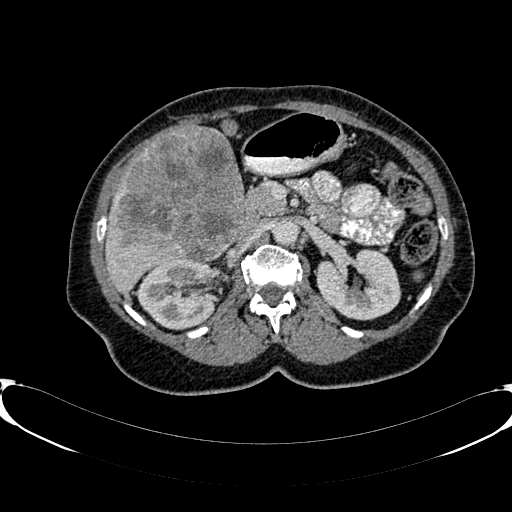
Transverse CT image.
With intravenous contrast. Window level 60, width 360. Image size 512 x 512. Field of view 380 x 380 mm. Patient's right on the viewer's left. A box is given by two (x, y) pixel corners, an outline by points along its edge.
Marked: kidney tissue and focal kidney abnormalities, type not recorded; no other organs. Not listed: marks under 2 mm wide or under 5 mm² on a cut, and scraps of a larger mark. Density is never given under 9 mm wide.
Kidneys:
Right kidney tissue: outline (173, 260) (203, 261) (215, 268) (218, 272) (220, 287) (214, 293) (215, 306) (208, 319) (199, 323) (195, 327) (170, 330) (170, 328) (165, 327) (147, 313) (143, 306) (140, 304) (138, 299) (138, 290) (140, 288) (140, 284) (143, 284) (147, 276) (161, 266) (161, 264) (164, 264) (166, 262) (165, 261), at the level of its interpolar region. Left kidney tissue: outline (362, 249) (373, 249) (374, 251) (383, 253) (386, 257) (388, 257) (393, 267) (395, 268) (397, 279) (399, 280) (399, 303) (389, 313) (381, 315) (380, 317) (375, 319) (354, 319) (345, 317) (322, 298) (317, 286) (317, 269) (319, 264) (322, 261) (331, 261) (340, 268) (348, 269) (348, 279) (346, 280) (346, 283) (348, 284) (350, 290) (363, 291) (369, 285) (368, 281) (363, 276) (358, 274) (353, 263) (356, 259) (357, 253); the slice crosses its interpolar region.
No lesion is recorded in either kidney on this cut.